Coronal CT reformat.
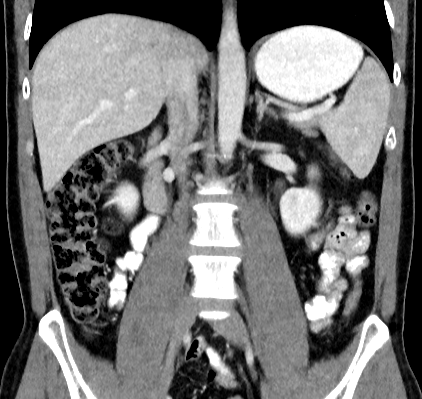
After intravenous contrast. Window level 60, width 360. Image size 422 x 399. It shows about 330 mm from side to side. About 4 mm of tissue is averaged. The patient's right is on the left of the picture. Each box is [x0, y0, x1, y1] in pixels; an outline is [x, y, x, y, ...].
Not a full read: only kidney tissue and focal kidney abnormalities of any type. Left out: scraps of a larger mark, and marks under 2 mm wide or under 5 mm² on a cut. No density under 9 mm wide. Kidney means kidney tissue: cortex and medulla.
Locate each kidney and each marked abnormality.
Right kidney tissue: outline [128, 184, 134, 187, 138, 192, 137, 212, 133, 216, 128, 216, 123, 213, 123, 211, 118, 204, 118, 199, 116, 196, 116, 193, 121, 187]. Left kidney tissue: in two parts, outline [309, 186, 316, 188, 316, 190, 320, 193, 321, 215, 310, 230, 306, 233, 294, 235, 287, 231, 283, 223, 280, 210, 281, 198, 288, 189, 307, 188] and [306, 164, 320, 181].
No focal abnormality is marked in either kidney on this image.